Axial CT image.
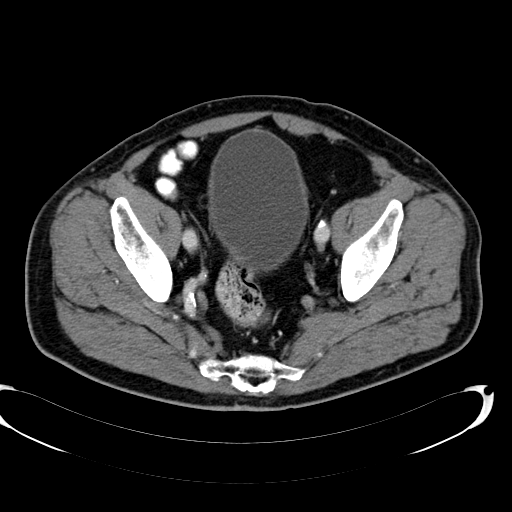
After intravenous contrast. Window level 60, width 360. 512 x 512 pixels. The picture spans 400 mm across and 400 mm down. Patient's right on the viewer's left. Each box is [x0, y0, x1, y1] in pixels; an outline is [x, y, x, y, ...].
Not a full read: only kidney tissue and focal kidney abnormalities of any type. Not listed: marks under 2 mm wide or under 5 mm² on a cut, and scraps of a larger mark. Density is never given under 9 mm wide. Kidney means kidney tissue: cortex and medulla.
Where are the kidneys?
The slice lies below the level of the kidney, by roughly 12 cm; no kidney tissue is cut.
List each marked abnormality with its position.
None.